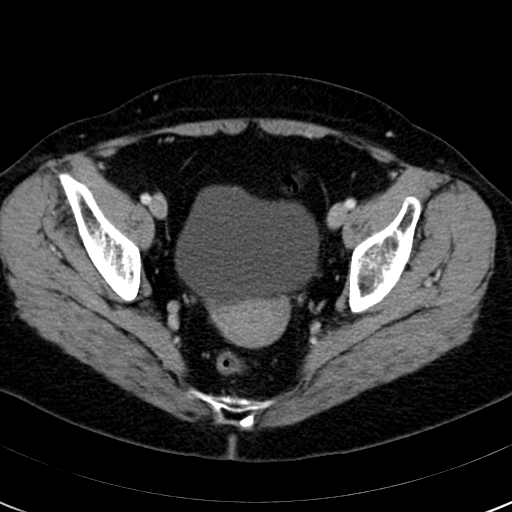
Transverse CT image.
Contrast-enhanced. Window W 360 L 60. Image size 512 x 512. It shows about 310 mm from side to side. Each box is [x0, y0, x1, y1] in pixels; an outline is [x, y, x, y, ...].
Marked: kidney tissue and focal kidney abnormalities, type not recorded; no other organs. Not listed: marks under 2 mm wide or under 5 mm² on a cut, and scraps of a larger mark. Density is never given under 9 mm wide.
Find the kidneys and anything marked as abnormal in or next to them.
This slice is roughly 16 cm below the level of the kidneys and shows no kidney.